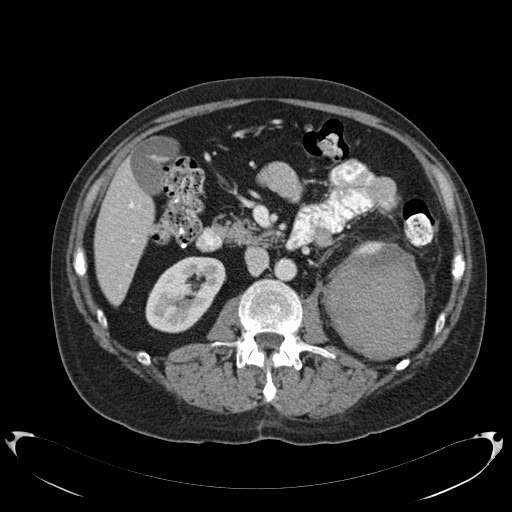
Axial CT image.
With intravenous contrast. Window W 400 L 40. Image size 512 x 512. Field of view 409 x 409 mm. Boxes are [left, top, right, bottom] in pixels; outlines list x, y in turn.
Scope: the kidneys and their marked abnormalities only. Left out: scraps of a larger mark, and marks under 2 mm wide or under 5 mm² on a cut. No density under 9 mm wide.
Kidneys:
Right kidney [144, 255, 227, 334]. Left kidney [350, 239, 387, 256].
93 x 82 mm focal lesion of the left kidney, outline [385, 244, 399, 245, 405, 252, 408, 253, 419, 273, 423, 286, 424, 283, 425, 306, 423, 312, 423, 330, 417, 344, 412, 349, 395, 357, 390, 357, 386, 359, 372, 359, 363, 353, 353, 350, 346, 344, 347, 342, 335, 327, 329, 313, 328, 315, 325, 306, 325, 291, 330, 276, 348, 254, 365, 252, 368, 254, 372, 253, 378, 251]; average density 55 HU, hypodense to the adjacent parenchyma (115 HU).